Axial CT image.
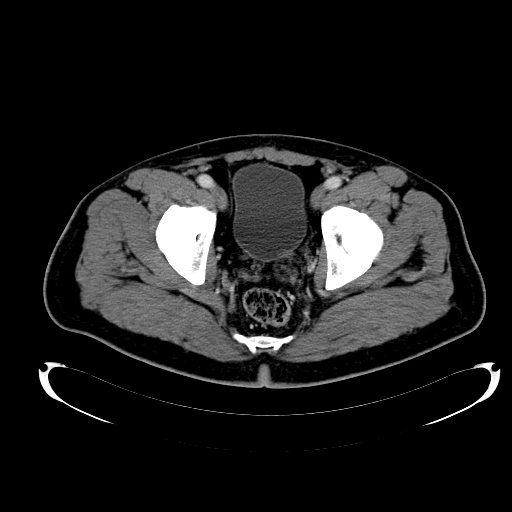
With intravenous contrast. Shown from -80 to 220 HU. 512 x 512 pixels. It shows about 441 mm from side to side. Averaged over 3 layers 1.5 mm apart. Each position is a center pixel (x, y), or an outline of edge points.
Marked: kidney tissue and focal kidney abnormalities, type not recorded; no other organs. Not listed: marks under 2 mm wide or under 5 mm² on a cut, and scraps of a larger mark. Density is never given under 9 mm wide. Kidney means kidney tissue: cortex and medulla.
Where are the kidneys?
No kidney is on this slice, which lies about 15 cm below the level of the kidneys.
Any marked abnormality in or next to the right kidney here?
No.
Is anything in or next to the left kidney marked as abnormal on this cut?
No.